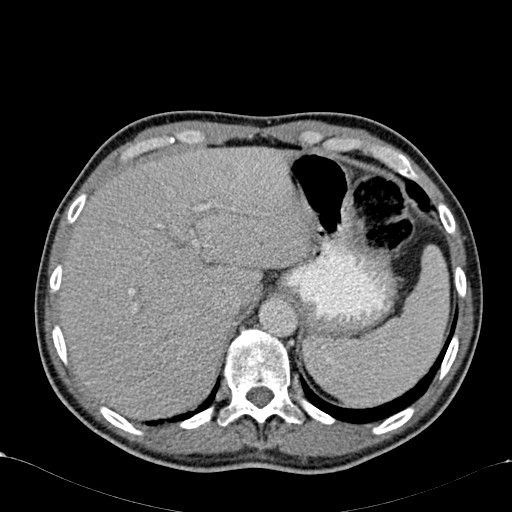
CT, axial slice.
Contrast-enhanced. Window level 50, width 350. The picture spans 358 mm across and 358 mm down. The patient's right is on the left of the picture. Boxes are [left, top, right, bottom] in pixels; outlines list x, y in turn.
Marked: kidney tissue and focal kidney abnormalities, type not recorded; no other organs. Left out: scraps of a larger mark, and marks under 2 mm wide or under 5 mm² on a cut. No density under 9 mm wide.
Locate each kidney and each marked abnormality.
This slice is about 3 cm above the level of the kidney and shows no kidney.